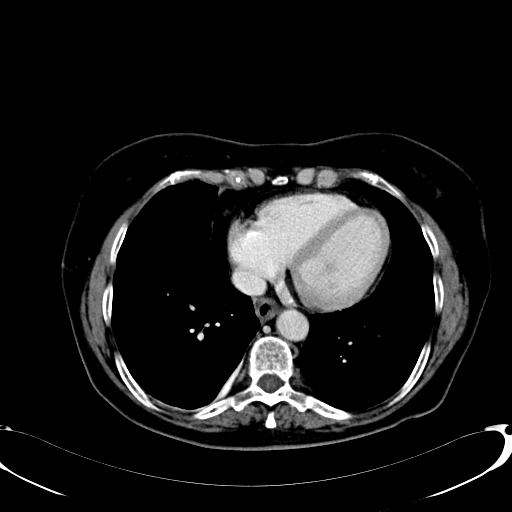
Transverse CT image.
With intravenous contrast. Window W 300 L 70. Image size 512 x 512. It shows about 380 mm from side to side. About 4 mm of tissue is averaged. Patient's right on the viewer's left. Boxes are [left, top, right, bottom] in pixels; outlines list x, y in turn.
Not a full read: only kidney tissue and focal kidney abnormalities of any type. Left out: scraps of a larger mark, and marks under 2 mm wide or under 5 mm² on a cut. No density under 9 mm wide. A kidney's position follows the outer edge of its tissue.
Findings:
This slice is roughly 8 cm above the level of the kidneys and shows no kidney.